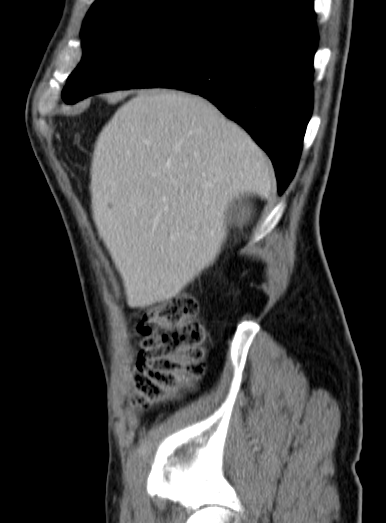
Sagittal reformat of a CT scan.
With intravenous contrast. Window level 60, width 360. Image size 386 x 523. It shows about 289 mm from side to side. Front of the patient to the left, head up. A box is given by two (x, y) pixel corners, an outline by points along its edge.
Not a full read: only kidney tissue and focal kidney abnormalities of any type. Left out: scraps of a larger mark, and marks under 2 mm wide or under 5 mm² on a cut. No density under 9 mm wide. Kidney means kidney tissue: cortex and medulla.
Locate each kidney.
No right kidney tissue is outlined on this cut, only the abnormality.
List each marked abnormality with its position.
- 3.1 x 1.9 cm abnormality of the right kidney, at (223, 192)-(253, 228); about 35 HU inside.